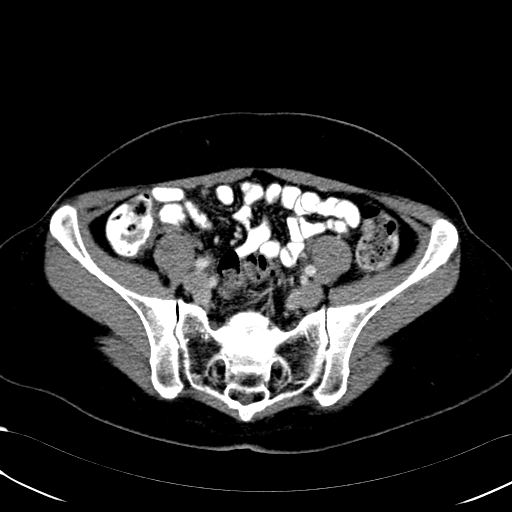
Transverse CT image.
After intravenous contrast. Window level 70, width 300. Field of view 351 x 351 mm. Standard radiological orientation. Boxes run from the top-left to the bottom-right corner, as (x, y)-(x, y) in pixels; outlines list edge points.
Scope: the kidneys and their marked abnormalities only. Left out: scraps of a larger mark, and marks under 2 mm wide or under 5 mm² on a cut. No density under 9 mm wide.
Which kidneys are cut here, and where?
The slice lies below the level of the kidneys, by about 8 cm; no kidney tissue is cut.
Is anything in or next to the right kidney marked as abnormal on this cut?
No.
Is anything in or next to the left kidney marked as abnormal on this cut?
No.